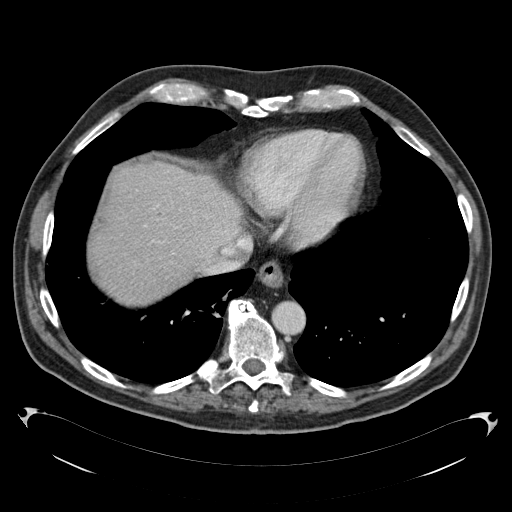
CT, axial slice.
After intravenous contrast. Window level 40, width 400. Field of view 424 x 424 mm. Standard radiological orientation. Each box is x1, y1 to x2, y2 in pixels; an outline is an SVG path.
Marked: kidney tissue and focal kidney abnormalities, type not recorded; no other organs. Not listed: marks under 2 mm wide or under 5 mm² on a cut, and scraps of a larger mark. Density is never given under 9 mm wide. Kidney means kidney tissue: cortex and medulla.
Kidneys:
The slice lies above the level of the kidney, by roughly 6 cm; no kidney tissue is cut.